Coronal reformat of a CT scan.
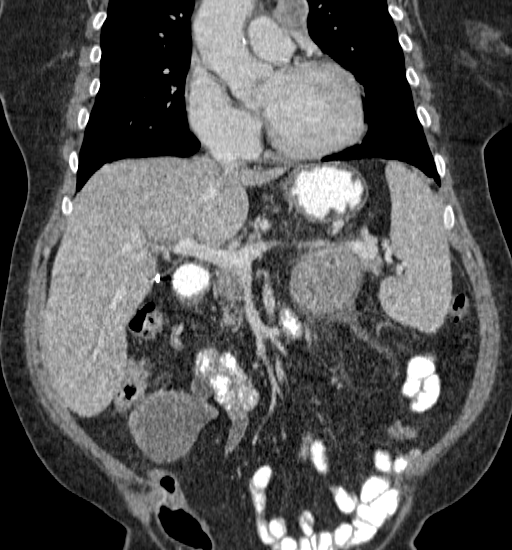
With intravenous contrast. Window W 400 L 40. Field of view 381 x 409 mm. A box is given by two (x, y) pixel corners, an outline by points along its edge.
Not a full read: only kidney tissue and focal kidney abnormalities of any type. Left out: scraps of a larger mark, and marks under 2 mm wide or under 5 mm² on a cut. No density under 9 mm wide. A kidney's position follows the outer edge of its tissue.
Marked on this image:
The right kidney is not seen on this cut. No left kidney tissue is outlined on this cut, only the mass.
[{"finding": "mass next to the left kidney", "size": "5.4 x 5.0 cm", "density": "about 60 HU inside", "notes": "more likely adrenal than renal", "location": "outline (325, 246) (340, 246) (345, 250) (356, 269) (358, 276) (358, 288) (351, 297) (351, 302) (345, 304) (340, 308) (342, 310) (333, 314) (313, 314) (293, 298) (291, 290) (292, 270) (296, 264) (306, 256)"}]